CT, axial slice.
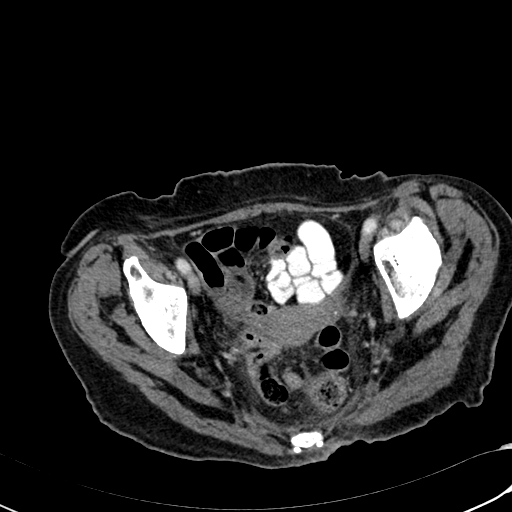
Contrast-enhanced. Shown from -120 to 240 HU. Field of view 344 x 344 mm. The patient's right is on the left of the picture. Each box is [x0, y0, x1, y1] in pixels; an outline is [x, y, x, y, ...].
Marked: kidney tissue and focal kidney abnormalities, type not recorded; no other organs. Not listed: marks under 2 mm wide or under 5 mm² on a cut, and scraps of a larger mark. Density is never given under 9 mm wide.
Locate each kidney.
This slice is about 13 cm below the level of the kidneys and shows no kidney.
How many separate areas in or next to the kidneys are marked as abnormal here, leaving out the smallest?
None.